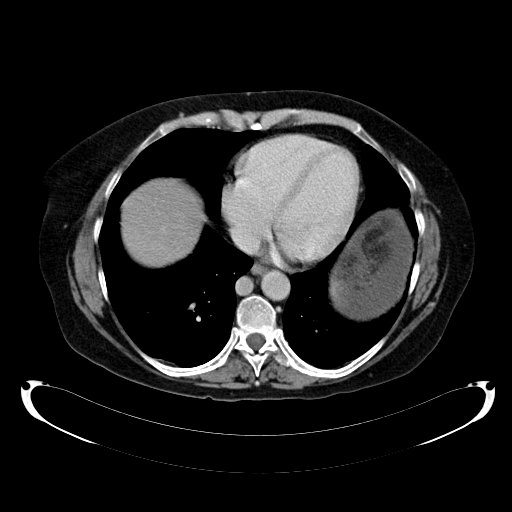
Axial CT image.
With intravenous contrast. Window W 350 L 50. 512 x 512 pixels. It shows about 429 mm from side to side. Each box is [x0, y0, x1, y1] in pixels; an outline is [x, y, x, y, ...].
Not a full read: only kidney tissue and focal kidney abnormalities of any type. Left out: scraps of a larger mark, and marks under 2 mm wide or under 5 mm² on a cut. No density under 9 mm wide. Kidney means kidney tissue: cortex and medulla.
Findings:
The slice lies above the level of the kidney, by about 7 cm; no kidney tissue is cut.